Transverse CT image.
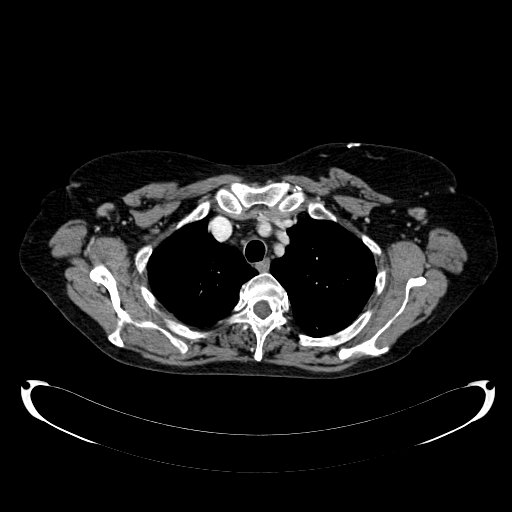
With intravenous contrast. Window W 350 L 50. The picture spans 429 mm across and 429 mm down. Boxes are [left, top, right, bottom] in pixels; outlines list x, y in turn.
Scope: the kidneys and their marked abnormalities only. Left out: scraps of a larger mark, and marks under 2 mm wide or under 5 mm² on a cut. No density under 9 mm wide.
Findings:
The slice lies above the level of the kidney, by roughly 20 cm; no kidney tissue is cut.